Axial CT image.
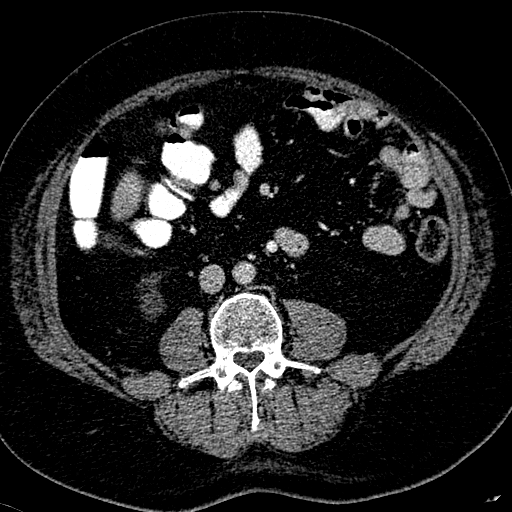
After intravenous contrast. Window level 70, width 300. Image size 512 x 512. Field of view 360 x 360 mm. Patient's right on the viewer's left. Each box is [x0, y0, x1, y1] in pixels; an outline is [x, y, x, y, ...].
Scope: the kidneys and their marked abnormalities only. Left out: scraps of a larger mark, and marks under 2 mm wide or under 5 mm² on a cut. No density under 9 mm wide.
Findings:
Right kidney tissue: outline [148, 278, 153, 278, 155, 280, 157, 279, 158, 292, 147, 293, 142, 300, 140, 299, 141, 283, 144, 279], at the level of its lower pole. The left kidney is not seen on this cut.
20 mm abnormality of the right kidney, at [141, 291, 168, 322]; about 5 HU inside.